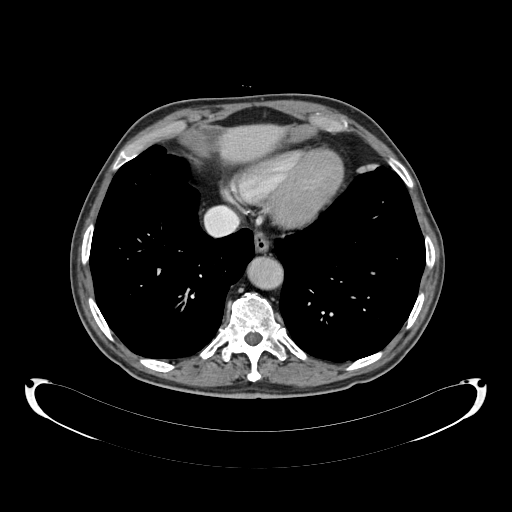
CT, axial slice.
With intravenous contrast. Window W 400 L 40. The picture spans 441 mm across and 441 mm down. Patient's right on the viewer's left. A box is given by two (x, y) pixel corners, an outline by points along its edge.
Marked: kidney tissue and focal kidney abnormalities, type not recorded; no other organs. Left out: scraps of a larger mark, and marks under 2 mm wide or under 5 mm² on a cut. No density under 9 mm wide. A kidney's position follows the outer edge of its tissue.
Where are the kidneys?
This slice is about 5 cm above the level of the kidneys and shows no kidney.
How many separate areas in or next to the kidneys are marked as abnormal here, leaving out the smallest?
None.